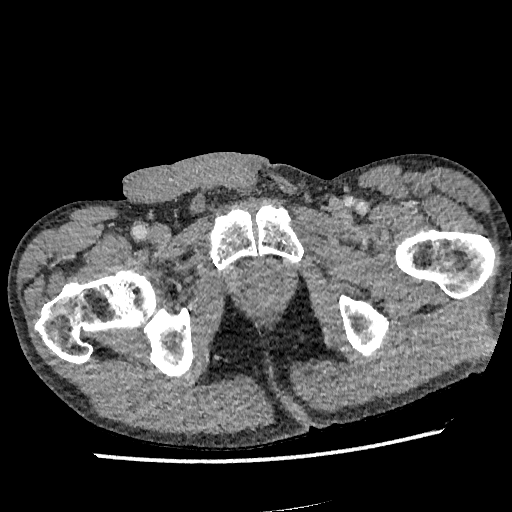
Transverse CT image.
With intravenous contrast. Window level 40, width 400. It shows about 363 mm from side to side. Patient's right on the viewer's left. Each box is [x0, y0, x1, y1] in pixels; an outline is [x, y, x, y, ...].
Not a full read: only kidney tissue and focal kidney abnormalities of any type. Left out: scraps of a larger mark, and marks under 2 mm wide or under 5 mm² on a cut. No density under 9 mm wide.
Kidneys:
No kidney is on this slice, which lies about 18 cm below the level of the kidneys.